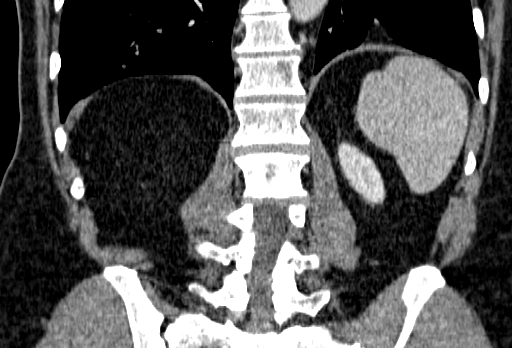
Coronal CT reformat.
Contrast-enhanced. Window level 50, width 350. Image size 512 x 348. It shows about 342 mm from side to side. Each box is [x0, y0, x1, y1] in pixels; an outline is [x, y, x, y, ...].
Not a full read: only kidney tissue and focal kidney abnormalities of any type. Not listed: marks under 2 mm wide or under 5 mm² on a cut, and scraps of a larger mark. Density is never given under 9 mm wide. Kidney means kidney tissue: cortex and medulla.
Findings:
No right kidney on this image. Left kidney tissue: [336, 140, 388, 204].
No abnormality is recorded in the left kidney on this cut.